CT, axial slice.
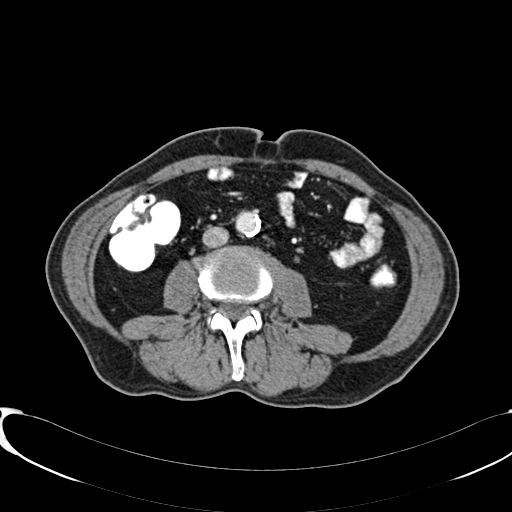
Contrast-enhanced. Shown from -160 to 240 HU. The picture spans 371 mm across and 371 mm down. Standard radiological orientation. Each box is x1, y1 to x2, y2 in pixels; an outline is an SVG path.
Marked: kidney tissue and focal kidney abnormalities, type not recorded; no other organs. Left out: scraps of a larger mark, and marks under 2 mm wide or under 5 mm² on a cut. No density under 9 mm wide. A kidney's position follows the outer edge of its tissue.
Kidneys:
No kidney is on this slice, which lies less than 3 cm below the level of the kidneys.